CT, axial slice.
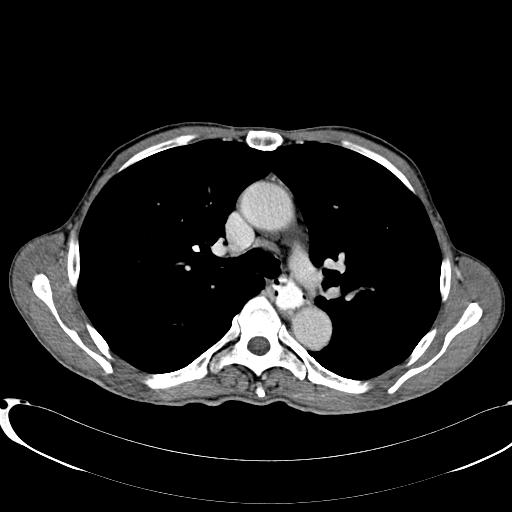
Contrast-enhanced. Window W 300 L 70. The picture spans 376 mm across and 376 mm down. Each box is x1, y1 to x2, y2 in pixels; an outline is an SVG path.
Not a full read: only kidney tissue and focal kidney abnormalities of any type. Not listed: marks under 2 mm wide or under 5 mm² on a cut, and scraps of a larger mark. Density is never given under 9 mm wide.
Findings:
This slice is roughly 16 cm above the level of the kidneys and shows no kidney.